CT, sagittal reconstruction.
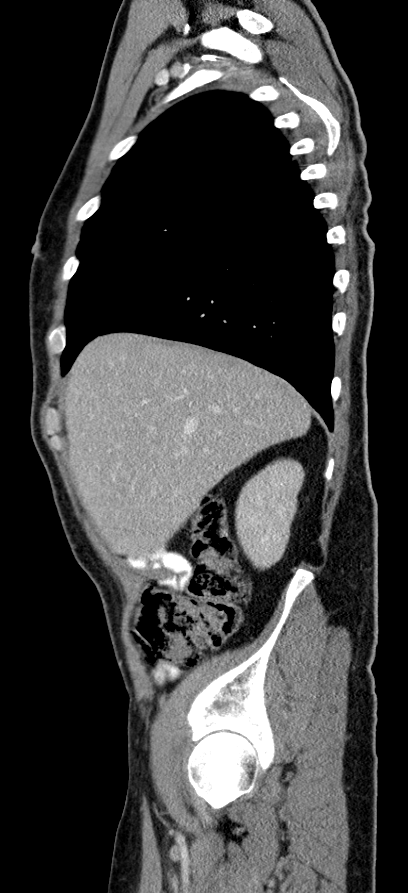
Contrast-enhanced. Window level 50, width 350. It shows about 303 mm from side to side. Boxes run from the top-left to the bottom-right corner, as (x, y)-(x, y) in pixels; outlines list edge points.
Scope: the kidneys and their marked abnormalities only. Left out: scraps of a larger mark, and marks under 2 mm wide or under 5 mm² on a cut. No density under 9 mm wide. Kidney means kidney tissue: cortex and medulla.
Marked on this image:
Right kidney (234, 458)-(305, 571).
The right kidney shows no marked focal lesion here.